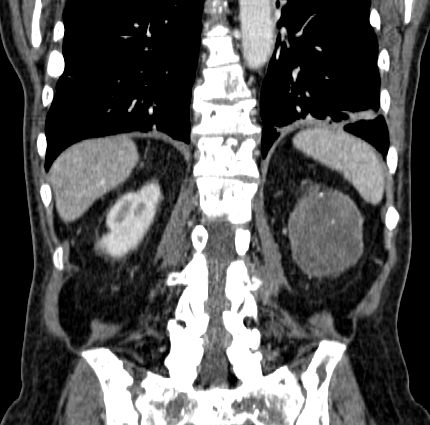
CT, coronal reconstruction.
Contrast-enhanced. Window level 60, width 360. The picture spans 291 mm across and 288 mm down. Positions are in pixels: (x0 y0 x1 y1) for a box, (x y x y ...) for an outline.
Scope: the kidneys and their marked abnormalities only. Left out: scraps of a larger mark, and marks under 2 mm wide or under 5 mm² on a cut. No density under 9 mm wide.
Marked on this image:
Right kidney tissue: outline (146 186 156 186 159 191 159 199 157 201 152 220 145 230 141 239 132 250 130 250 124 255 116 256 111 254 101 245 101 240 104 235 109 231 107 227 107 215 110 209 123 195 127 195 129 193 136 194 140 190 143 190). No left kidney tissue is outlined on this cut, only the abnormality.
The left kidney has an abnormality of 60 mm, outline (314 190 337 190 344 195 348 195 362 215 361 224 364 248 360 258 353 265 345 270 340 270 333 274 329 274 325 277 314 277 310 274 306 274 303 269 297 265 292 256 293 249 291 247 292 243 290 241 288 230 290 215 294 211 297 204 304 195); attenuation near 35 HU.
No abnormality is recorded in the right kidney on this cut.